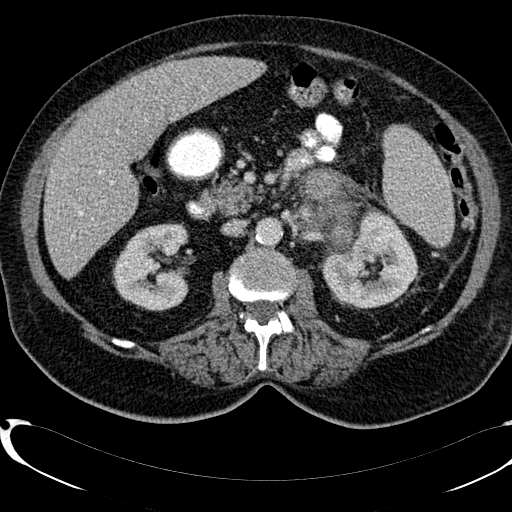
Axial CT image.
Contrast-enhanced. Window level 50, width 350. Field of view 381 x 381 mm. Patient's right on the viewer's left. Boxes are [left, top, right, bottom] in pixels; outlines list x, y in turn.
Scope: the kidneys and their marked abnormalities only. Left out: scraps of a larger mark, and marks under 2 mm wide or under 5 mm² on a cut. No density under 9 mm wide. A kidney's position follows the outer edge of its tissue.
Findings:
Right kidney [112, 222, 190, 312], at the level of its interpolar region. Left kidney tissue: outline [368, 214, 382, 215, 385, 218, 391, 220, 399, 228, 404, 237, 406, 238, 406, 240, 409, 242, 411, 249, 413, 250, 415, 255, 415, 260, 417, 261, 417, 277, 411, 283, 406, 292, 398, 300, 391, 302, 390, 304, 376, 306, 375, 308, 357, 308, 356, 306, 347, 304, 346, 302, 340, 300, 332, 292, 327, 282, 325, 281, 323, 266, 328, 257, 330, 257, 331, 255, 343, 254, 346, 258, 349, 259, 354, 259, 356, 257, 355, 252, 352, 250, 355, 246, 356, 239, 359, 237, 360, 234, 361, 220, 365, 218].
[{"finding": "mass next to the left kidney", "size": "63 by 30 mm", "density": "average density 50 HU, darker than the nearby kidney tissue (about 105 HU)", "notes": "more likely arising from the adrenal gland than from the kidney", "location": "outline [314, 169, 328, 169, 334, 172, 348, 196, 356, 206, 351, 233, 351, 243, 346, 248, 337, 249, 333, 245, 333, 231, 327, 222, 321, 223, 319, 220, 321, 203, 309, 196, 306, 192, 306, 181, 309, 174]"}]
No focal abnormality is marked in the right kidney on this image.